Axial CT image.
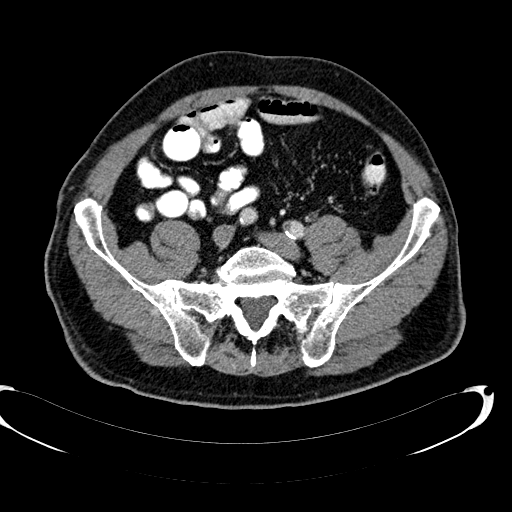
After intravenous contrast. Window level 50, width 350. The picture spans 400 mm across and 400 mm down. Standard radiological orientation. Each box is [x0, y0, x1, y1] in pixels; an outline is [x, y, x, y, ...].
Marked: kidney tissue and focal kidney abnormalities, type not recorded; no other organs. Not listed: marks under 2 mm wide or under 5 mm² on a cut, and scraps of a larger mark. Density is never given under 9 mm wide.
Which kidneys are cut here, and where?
No kidney is on this slice, which lies about 7 cm below the level of the kidney.
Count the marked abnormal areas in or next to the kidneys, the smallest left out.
None.